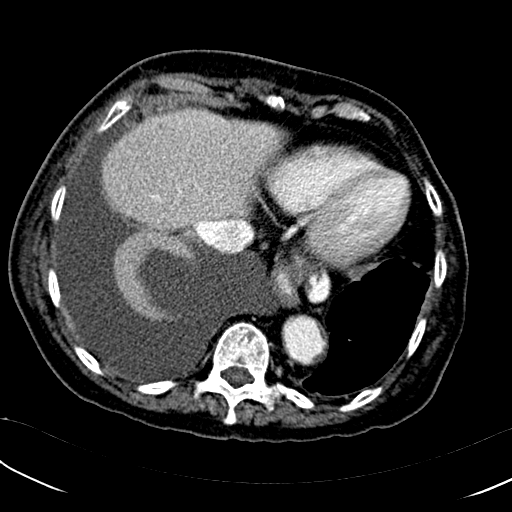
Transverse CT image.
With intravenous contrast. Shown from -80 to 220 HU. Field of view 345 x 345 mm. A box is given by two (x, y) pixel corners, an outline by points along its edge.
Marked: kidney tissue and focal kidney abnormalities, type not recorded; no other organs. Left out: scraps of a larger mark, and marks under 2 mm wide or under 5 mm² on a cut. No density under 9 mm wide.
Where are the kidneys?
The slice lies above the level of the kidney, by about 3 cm; no kidney tissue is cut.
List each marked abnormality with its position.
None.